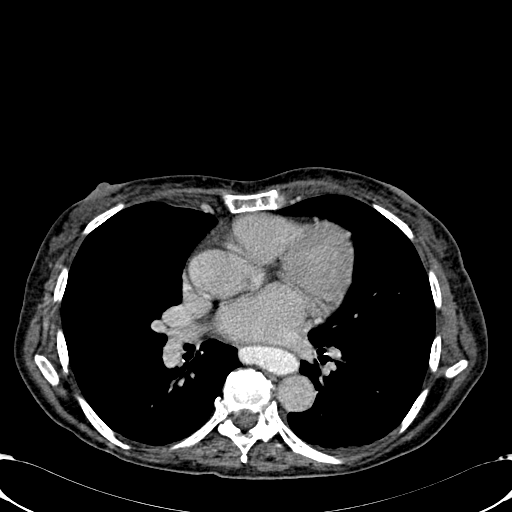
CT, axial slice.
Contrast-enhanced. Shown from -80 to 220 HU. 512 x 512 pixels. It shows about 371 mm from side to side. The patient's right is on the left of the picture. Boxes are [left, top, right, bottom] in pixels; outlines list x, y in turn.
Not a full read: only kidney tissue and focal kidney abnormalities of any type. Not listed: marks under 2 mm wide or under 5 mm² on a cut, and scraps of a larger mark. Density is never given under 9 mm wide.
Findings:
No kidney is on this slice, which lies about 16 cm above the level of the kidneys.